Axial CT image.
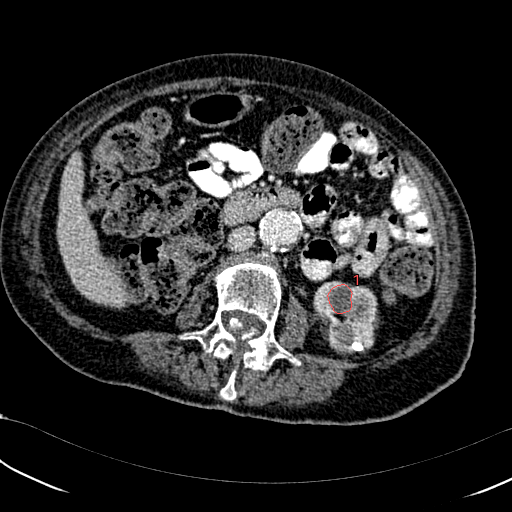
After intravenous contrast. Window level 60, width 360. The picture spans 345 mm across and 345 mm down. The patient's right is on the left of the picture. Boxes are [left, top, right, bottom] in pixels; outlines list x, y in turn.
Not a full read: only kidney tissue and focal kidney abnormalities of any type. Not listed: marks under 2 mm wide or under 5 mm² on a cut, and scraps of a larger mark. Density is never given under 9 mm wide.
The right kidney is not seen on this cut. Left kidney tissue: outline [330, 281, 348, 283, 353, 286, 367, 286, 372, 290, 377, 298, 377, 319, 375, 321, 375, 326, 373, 329, 375, 338, 364, 351, 335, 351, 327, 343, 326, 336, 332, 320, 329, 316, 320, 314, 316, 310, 314, 299, 317, 290, 325, 283], cut through its lower pole.
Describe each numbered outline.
1. The left kidney has a lesion of 18 x 16 mm, anterior part, mean about 20 HU, lower than the kidney tissue beside it (about 115 HU).